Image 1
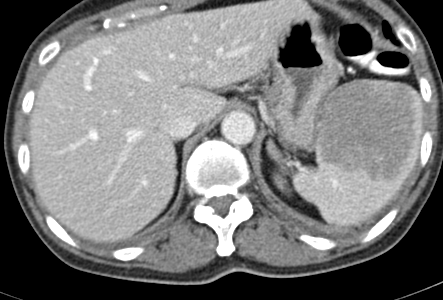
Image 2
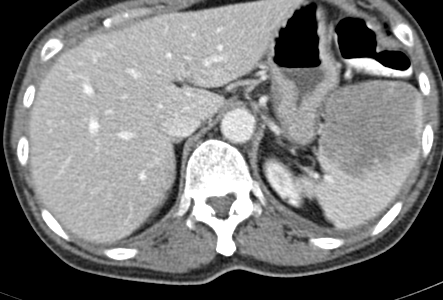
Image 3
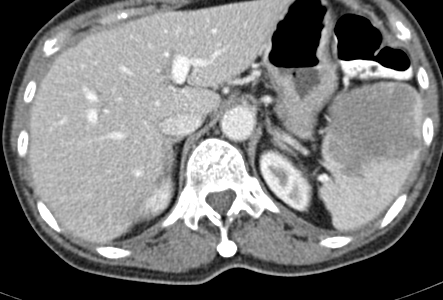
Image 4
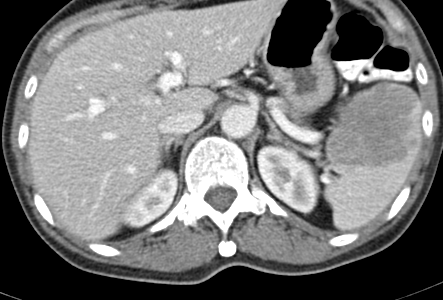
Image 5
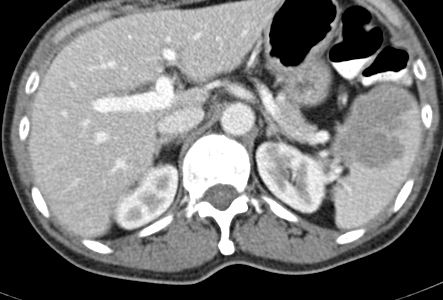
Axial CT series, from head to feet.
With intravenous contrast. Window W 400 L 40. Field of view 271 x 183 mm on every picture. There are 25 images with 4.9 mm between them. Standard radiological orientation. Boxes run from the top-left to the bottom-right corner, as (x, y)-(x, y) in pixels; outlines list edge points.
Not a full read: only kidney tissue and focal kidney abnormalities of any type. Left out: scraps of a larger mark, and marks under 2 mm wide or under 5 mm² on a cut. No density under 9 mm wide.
Left kidney: first seen on image 2. The right kidney comes into view on image 3. Image 5: right kidney (113, 163)-(180, 232) and left kidney (254, 141)-(328, 215). Lesion of the left kidney, on image 2 at (284, 196)-(291, 202); smaller than 5 mm in this plane. A further lesion on the left goes on past image 5.
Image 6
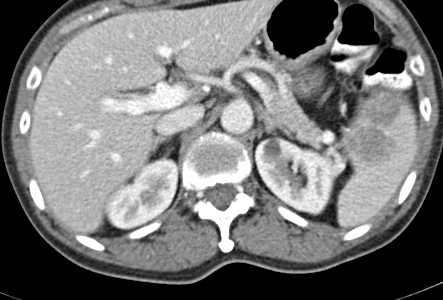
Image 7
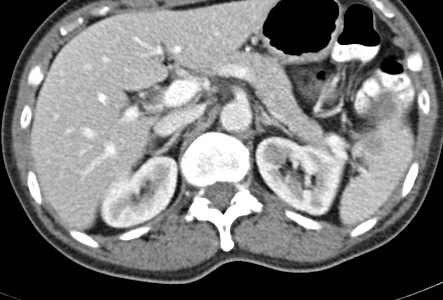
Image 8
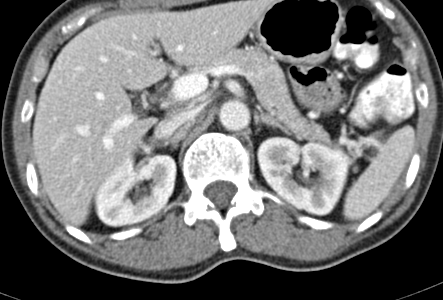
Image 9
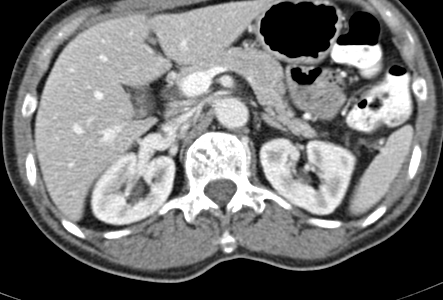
On image 9, right kidney (90, 153)-(177, 227) and left kidney (258, 136)-(357, 217). Lesion of the left kidney, anteromedial upper pole, 14 by 13 mm, on images 5 to 7, widest on image 6 at (262, 136)-(283, 160); attenuation near 25 HU, lower than the kidney tissue beside it (about 150 HU).
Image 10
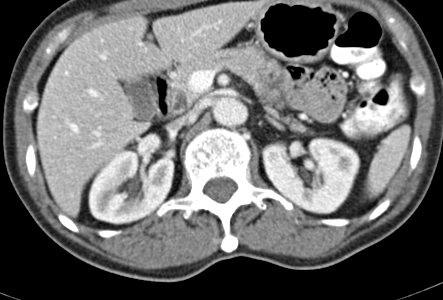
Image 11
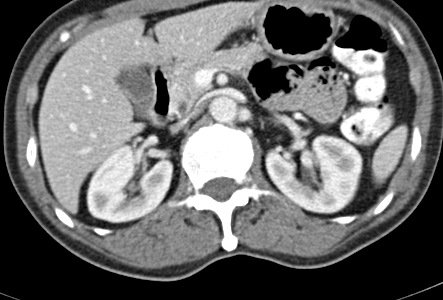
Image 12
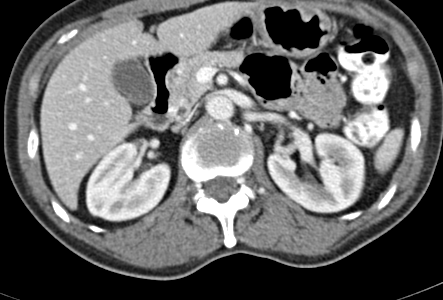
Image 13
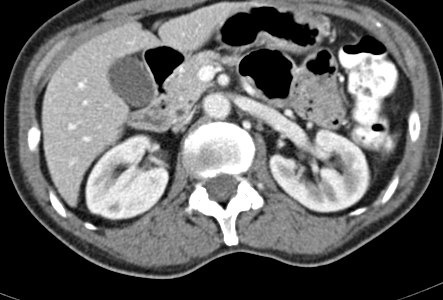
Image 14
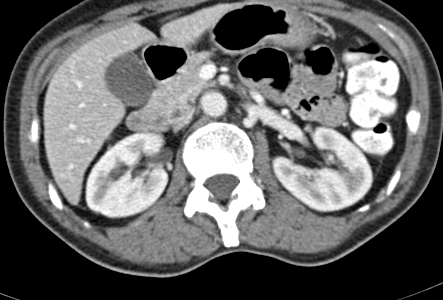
On image 12, right kidney (84, 141)-(172, 223) and left kidney (265, 131)-(366, 215).
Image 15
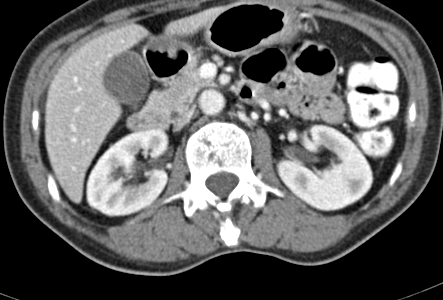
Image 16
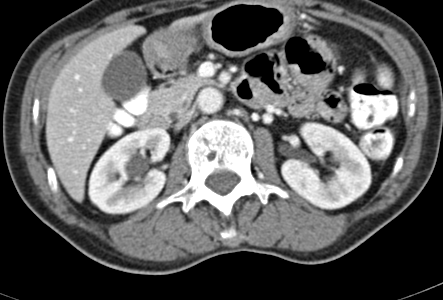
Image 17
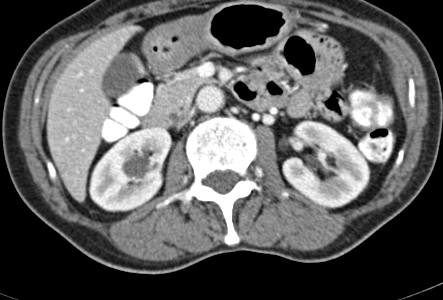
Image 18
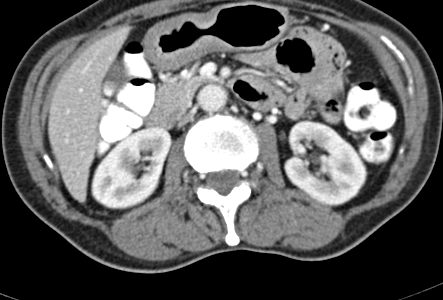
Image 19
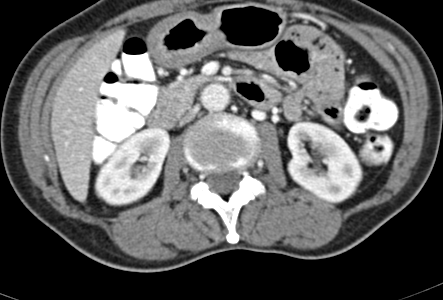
Image 15: right kidney (84, 127)-(170, 218) and left kidney (277, 123)-(375, 212). 16 by 15 mm lesion of the right kidney, at the junction of the lower pole and interpolar region, seen from image 15 to 18; on image 17 it is at (121, 154)-(150, 180); about 20 HU inside, close to water in density.
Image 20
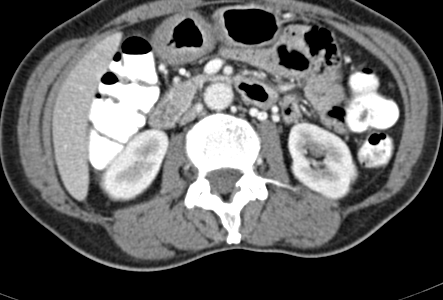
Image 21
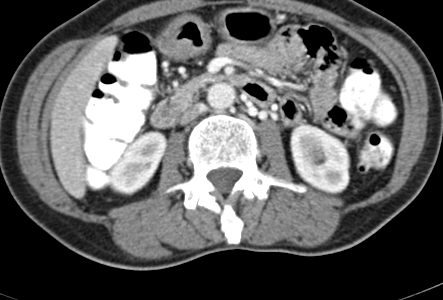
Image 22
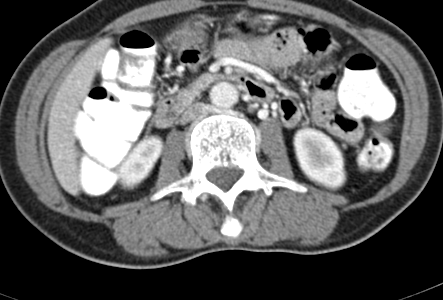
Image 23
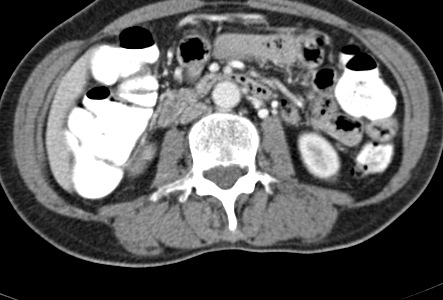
Image 21: right kidney (106, 131)-(168, 195) and left kidney (290, 121)-(351, 196). No lesion is marked on images 20 to 23. Right kidney: last seen on image 23.
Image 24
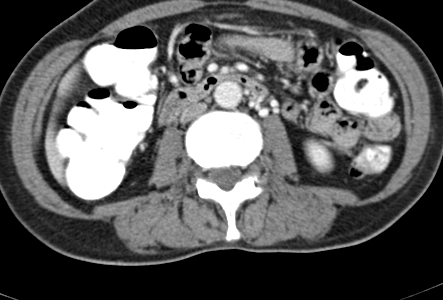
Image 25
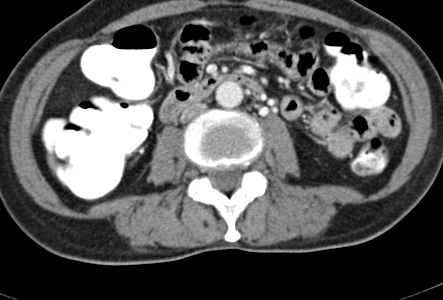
Image 24: left kidney (304, 139)-(333, 171). Images 24 to 25: no lesion recorded. Left kidney: last seen on image 24.
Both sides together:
Right kidney: about 10.5 cm long, about 120 mL of kidney tissue, one marked lesion.
The left kidney measures about 12 cm from pole to pole (tissue volume about 140 mL), with two marked lesions.